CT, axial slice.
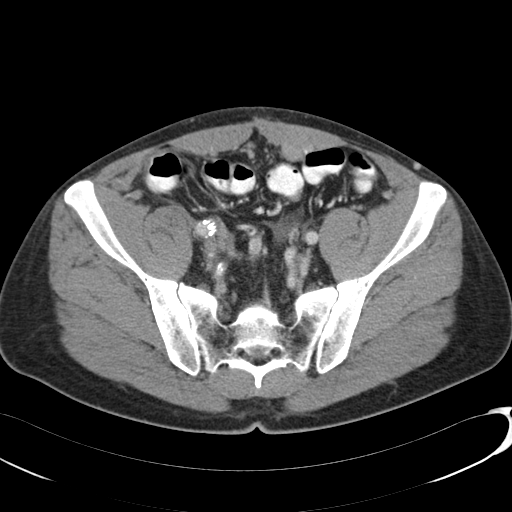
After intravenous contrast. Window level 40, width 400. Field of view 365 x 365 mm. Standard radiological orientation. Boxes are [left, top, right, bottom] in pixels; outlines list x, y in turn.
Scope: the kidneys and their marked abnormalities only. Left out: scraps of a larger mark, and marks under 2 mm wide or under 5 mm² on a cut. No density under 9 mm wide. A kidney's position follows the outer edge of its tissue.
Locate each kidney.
No kidney is on this slice, which lies roughly 11 cm below the level of the kidneys.
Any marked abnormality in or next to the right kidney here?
No.
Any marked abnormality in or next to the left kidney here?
No.